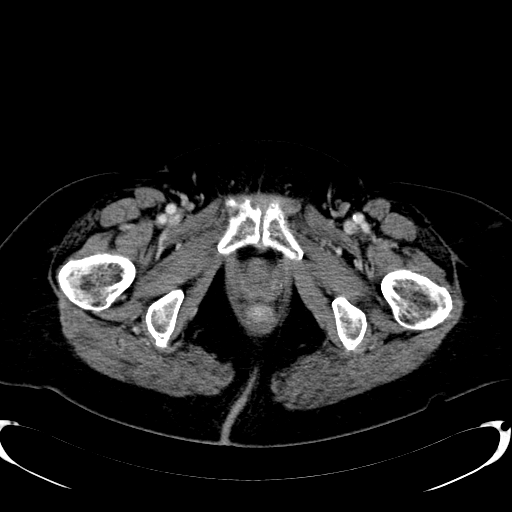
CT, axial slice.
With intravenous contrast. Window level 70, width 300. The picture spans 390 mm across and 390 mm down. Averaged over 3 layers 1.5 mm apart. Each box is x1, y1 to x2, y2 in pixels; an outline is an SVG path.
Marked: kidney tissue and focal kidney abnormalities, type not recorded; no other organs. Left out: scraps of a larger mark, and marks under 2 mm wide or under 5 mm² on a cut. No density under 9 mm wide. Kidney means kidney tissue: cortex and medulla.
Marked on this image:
No kidney is on this slice, which lies roughly 20 cm below the level of the kidney.